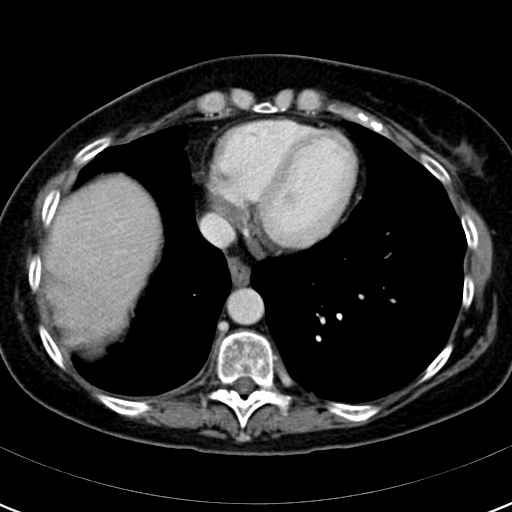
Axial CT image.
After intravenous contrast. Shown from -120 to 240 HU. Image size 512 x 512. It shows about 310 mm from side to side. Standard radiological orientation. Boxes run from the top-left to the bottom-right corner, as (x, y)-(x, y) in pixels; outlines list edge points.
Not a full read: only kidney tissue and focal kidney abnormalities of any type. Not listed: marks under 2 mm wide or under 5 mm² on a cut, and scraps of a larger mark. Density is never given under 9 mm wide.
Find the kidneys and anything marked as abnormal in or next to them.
No kidney is on this slice, which lies about 6 cm above the level of the kidneys.